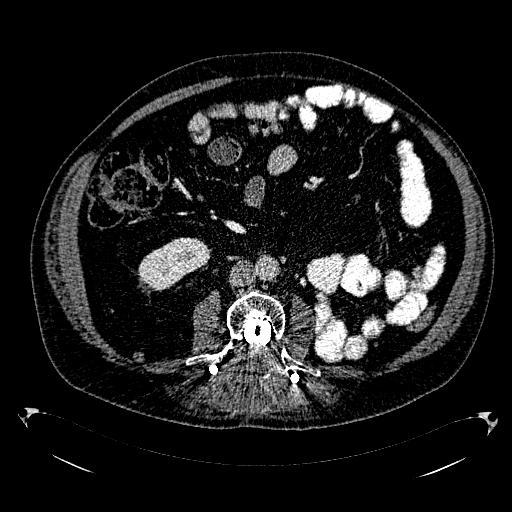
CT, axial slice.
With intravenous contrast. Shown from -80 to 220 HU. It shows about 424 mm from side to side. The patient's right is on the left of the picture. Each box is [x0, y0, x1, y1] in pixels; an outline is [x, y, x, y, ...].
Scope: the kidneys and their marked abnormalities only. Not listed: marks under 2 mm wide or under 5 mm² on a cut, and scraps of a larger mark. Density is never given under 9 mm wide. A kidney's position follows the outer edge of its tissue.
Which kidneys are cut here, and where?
Right kidney tissue: [138, 237, 211, 291], cut through its lower third. The left kidney is not seen on this cut.
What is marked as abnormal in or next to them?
The right kidney shows no marked focal abnormality here.